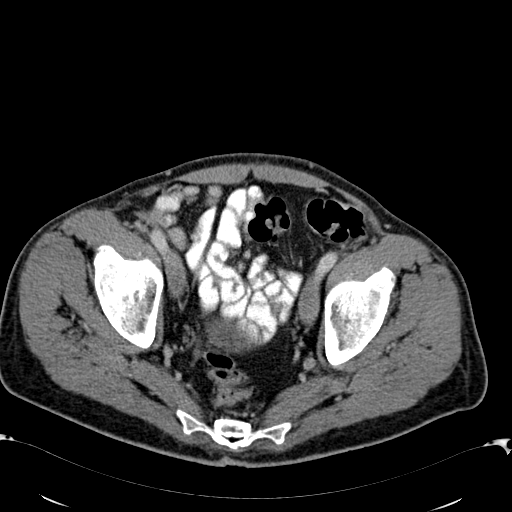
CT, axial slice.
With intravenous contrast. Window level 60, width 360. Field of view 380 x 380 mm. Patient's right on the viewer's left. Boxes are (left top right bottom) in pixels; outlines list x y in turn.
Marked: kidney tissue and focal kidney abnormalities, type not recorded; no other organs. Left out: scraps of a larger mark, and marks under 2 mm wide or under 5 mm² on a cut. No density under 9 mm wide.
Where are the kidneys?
The slice lies below the level of the kidneys, by about 6 cm; no kidney tissue is cut.
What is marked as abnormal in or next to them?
None.